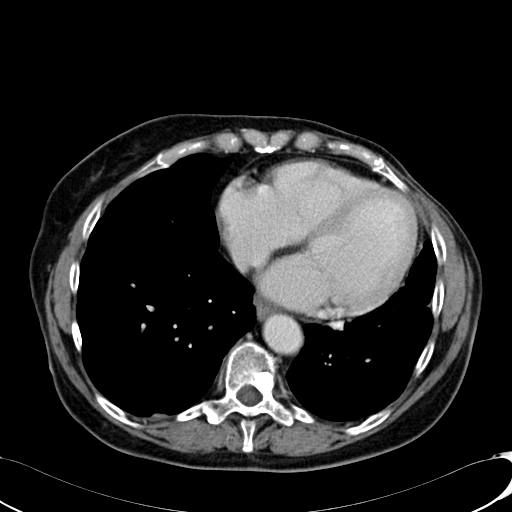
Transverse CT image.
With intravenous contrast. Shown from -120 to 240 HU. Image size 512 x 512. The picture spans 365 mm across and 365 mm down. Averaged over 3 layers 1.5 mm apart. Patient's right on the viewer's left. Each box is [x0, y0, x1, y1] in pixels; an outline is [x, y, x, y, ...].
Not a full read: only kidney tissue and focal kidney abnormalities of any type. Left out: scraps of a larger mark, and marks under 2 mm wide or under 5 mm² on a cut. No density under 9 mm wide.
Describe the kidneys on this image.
No kidney is on this slice, which lies about 6 cm above the level of the kidneys.